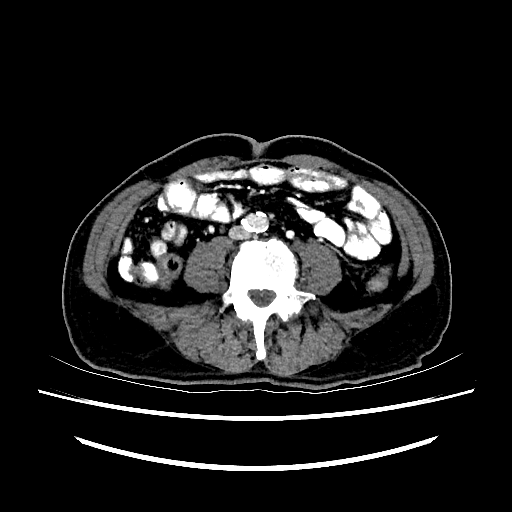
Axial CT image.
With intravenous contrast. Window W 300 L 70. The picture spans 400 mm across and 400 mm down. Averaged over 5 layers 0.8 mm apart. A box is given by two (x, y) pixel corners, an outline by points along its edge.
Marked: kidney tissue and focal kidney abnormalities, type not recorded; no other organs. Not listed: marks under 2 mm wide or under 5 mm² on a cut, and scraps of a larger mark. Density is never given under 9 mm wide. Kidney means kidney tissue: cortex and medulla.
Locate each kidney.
No kidney is on this slice, which lies less than 3 cm below the level of the kidneys.
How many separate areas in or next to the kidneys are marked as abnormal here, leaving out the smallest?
None.